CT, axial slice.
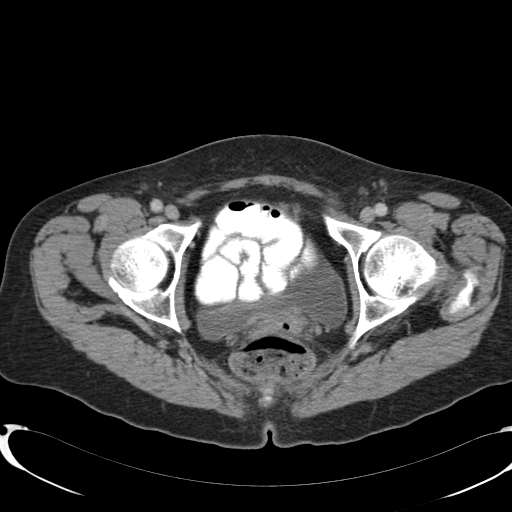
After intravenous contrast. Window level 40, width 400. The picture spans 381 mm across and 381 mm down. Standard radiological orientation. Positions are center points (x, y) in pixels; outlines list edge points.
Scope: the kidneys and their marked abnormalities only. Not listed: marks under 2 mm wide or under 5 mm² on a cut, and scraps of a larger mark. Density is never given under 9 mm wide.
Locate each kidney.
This slice is roughly 15 cm below the level of the kidneys and shows no kidney.
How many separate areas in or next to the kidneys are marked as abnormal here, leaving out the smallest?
None.